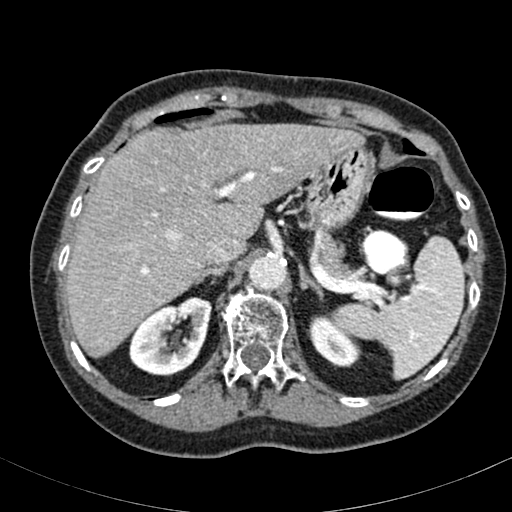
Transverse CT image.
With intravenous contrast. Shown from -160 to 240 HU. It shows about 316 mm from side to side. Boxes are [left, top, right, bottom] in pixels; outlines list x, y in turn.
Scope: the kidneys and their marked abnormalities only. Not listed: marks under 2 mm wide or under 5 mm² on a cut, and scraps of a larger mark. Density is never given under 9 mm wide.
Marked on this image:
Right kidney tissue: [128, 296, 213, 377]. Left kidney [309, 316, 360, 368], cut through its upper pole.
No focal abnormality is marked in either kidney on this image.